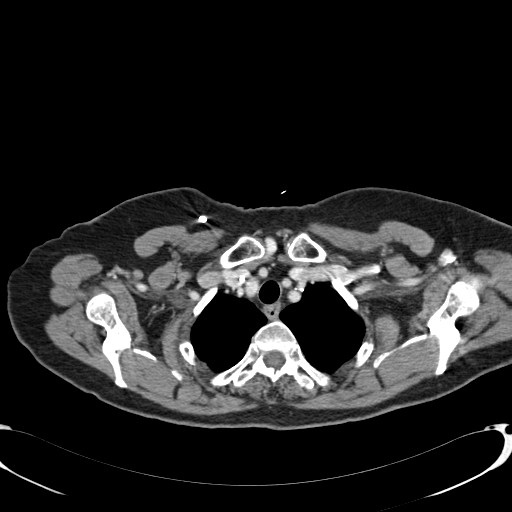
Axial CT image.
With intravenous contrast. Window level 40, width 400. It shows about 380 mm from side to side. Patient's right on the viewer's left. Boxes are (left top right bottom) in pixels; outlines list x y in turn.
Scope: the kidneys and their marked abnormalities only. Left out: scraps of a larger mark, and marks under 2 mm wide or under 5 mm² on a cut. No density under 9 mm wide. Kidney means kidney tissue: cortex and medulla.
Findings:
No kidney is on this slice, which lies about 23 cm above the level of the kidneys.